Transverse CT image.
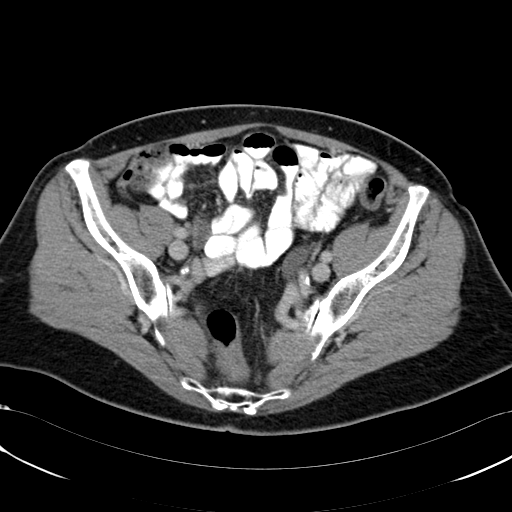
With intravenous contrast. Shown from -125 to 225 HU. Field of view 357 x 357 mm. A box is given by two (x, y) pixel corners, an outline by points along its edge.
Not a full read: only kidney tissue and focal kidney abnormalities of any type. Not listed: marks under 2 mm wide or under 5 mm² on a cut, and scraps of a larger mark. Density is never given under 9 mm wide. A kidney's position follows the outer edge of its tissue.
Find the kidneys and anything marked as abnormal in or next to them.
This slice is about 6 cm below the level of the kidneys and shows no kidney.